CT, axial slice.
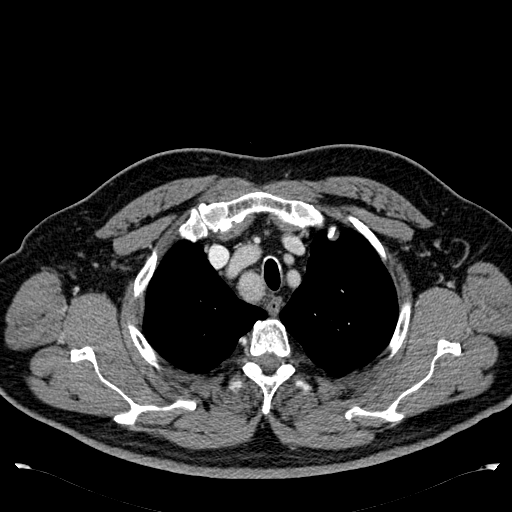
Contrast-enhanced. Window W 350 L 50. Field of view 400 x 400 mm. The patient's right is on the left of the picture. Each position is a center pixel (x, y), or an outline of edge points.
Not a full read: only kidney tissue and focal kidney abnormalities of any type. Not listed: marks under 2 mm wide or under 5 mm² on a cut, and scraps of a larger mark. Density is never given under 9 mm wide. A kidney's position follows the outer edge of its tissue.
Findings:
This slice is roughly 23 cm above the level of the kidneys and shows no kidney.